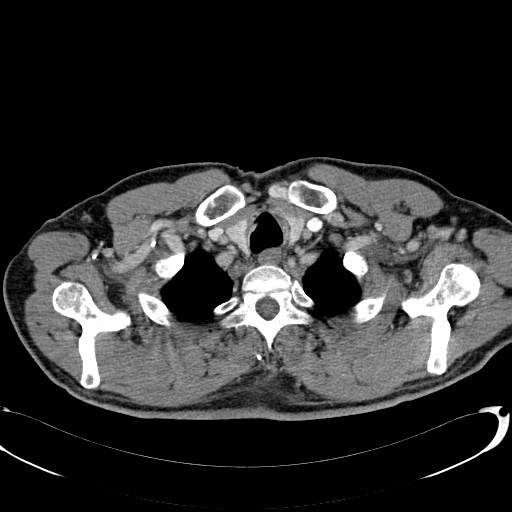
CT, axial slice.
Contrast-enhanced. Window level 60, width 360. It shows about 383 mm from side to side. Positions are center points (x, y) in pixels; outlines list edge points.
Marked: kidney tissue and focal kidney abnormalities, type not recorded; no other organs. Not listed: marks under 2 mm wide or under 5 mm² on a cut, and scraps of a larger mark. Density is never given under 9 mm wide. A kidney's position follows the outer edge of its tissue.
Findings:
This slice is about 29 cm above the level of the kidneys and shows no kidney.